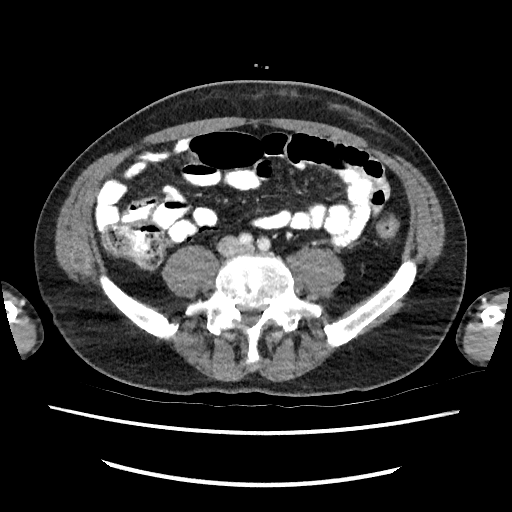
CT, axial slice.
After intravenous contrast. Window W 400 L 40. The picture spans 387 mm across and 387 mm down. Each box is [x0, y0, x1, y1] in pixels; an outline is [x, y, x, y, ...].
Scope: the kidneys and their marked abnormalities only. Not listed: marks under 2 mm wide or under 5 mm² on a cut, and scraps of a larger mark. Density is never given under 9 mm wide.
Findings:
The slice lies below the level of the kidney, by about 5 cm; no kidney tissue is cut.